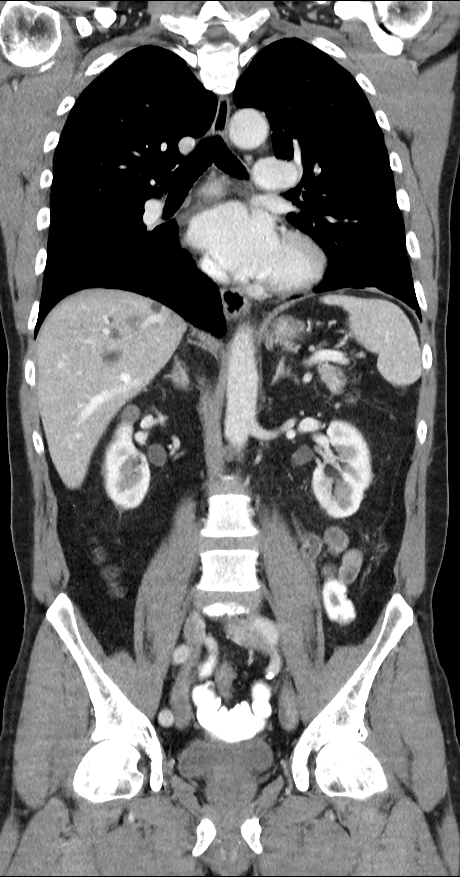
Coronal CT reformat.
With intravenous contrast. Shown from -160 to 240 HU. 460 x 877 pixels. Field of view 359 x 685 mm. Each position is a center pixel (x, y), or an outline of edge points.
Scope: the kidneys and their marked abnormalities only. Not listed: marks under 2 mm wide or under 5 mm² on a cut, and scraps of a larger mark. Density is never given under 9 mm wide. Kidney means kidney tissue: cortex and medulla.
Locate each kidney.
Right kidney tissue: outline (120, 425) (130, 425) (132, 427) (133, 445) (138, 453) (142, 457) (146, 458) (150, 470) (150, 482) (145, 498) (140, 506) (131, 511) (126, 511) (118, 507) (109, 497) (105, 486) (105, 454) (113, 441) (115, 433). Left kidney tissue: outline (334, 420) (346, 422) (354, 426) (361, 433) (369, 449) (371, 466) (371, 481) (363, 495) (359, 508) (350, 517) (341, 519) (334, 519) (325, 512) (320, 506) (312, 489) (312, 478) (319, 463) (324, 464) (325, 471) (330, 476) (333, 477) (334, 487) (335, 486) (335, 481) (341, 477) (337, 469) (342, 466) (342, 464) (337, 460) (338, 455) (331, 446) (328, 436) (328, 427) (330, 422).
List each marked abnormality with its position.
- 1.8 x 1.3 cm lesion of the right kidney, at center (130, 415); average density 45 HU, darker than the nearby kidney tissue (about 160 HU).
No focal abnormality is marked in the left kidney on this image.